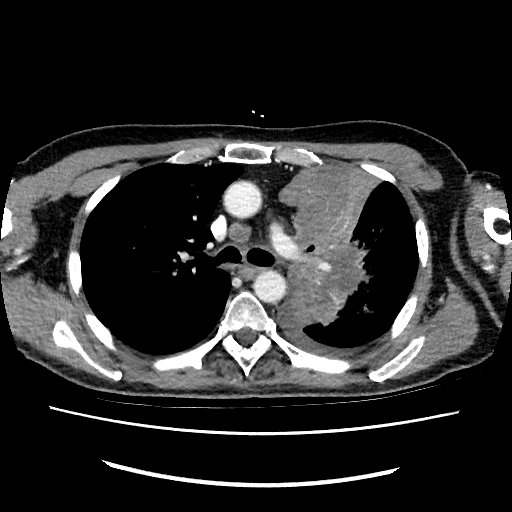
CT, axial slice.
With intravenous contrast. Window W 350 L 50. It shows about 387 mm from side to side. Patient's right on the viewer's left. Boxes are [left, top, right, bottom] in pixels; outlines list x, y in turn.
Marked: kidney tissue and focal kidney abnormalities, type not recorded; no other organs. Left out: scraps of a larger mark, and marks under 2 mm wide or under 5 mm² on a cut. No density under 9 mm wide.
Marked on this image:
No kidney is on this slice, which lies roughly 18 cm above the level of the kidney.